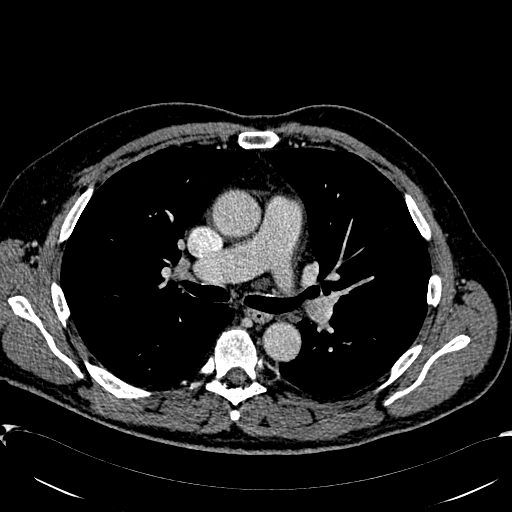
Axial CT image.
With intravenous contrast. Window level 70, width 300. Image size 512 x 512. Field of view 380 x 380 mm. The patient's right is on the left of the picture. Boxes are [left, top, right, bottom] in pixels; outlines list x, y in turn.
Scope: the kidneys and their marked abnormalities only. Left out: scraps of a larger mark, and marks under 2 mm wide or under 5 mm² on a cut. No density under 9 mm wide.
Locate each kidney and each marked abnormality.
This slice is about 17 cm above the level of the kidney and shows no kidney.